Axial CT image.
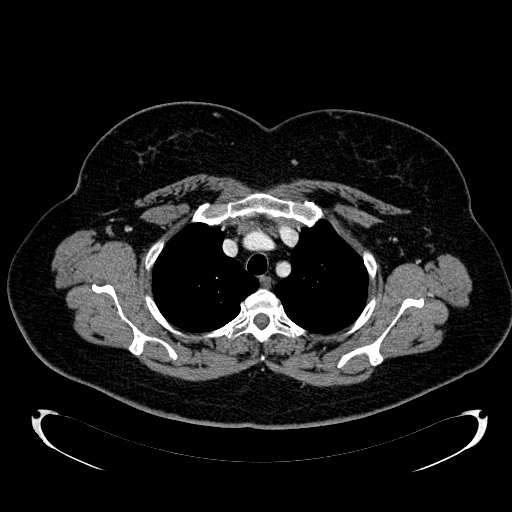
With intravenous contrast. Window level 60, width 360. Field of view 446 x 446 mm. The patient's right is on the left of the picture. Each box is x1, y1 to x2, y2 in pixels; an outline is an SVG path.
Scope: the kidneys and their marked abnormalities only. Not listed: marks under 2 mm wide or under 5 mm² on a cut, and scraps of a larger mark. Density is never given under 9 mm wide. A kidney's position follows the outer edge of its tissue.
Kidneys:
The slice lies above the level of the kidneys, by about 22 cm; no kidney tissue is cut.